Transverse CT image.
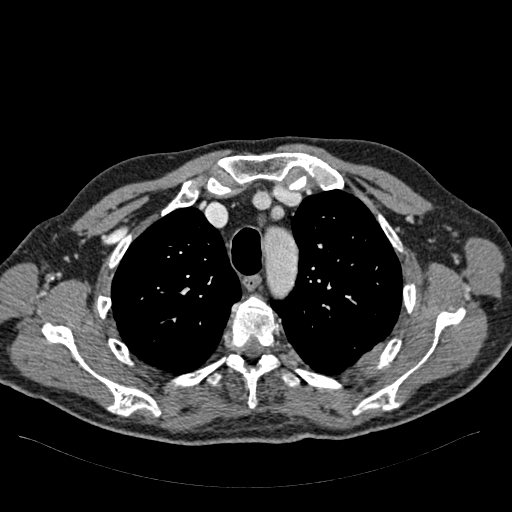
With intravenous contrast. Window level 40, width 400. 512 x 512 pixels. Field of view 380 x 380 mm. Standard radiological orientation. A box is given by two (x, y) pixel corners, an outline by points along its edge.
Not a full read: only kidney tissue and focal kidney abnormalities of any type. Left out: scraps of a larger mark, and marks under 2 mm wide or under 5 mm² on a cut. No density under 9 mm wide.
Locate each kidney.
No kidney is on this slice, which lies about 21 cm above the level of the kidneys.
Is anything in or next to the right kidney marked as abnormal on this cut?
No.
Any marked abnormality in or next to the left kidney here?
No.